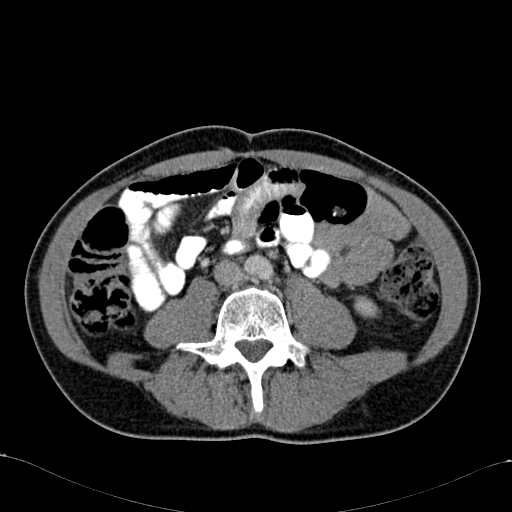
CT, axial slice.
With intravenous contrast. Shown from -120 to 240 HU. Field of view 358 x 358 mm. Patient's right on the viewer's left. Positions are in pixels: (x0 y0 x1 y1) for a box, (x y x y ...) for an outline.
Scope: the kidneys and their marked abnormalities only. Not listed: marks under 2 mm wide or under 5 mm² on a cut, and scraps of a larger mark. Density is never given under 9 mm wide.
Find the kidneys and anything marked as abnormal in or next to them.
No right kidney on this image. The left renal parenchyma is at (353 294 381 321), cut through its lower pole.
No focal abnormality is marked in the left kidney on this image.